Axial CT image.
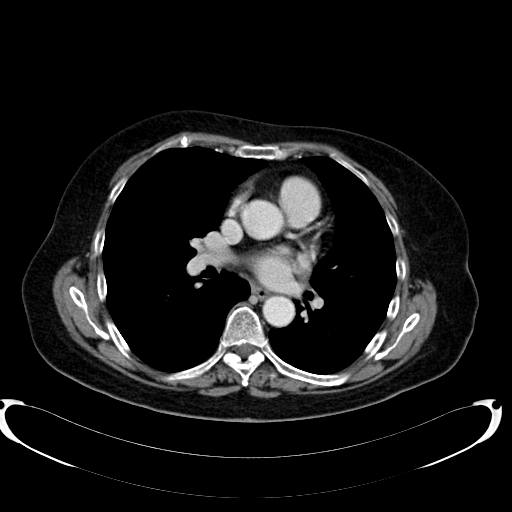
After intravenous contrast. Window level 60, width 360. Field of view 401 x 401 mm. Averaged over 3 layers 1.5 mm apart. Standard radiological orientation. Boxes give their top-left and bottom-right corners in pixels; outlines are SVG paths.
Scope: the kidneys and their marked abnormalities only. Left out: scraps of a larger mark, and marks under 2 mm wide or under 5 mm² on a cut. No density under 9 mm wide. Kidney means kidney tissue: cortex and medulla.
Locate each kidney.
This slice is roughly 12 cm above the level of the kidneys and shows no kidney.
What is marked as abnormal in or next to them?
None.